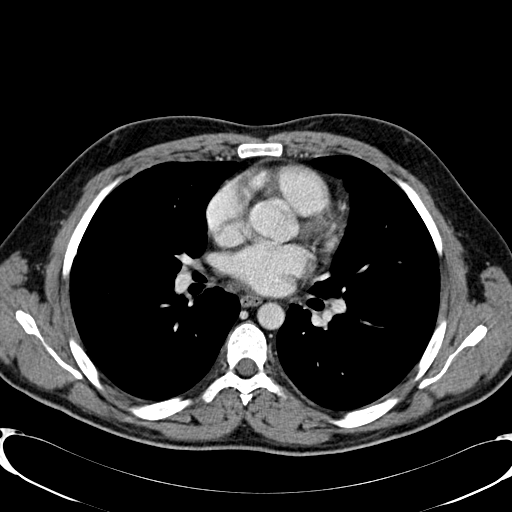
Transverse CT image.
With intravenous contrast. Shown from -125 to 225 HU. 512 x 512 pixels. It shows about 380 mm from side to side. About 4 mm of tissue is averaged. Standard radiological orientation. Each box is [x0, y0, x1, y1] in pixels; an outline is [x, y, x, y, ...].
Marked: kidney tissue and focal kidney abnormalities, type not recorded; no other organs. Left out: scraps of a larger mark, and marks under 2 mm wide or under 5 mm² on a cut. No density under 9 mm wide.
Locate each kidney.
No kidney is on this slice, which lies roughly 12 cm above the level of the kidneys.
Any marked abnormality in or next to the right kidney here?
No.
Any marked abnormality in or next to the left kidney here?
No.